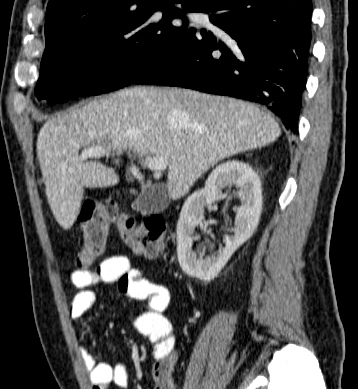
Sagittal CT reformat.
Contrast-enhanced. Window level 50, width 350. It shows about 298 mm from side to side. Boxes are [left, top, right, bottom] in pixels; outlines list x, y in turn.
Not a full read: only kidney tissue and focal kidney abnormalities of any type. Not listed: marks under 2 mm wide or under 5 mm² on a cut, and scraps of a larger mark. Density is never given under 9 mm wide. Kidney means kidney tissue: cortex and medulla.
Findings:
The right renal parenchyma is at [175, 158, 265, 283].
The right kidney shows no marked focal abnormality here.